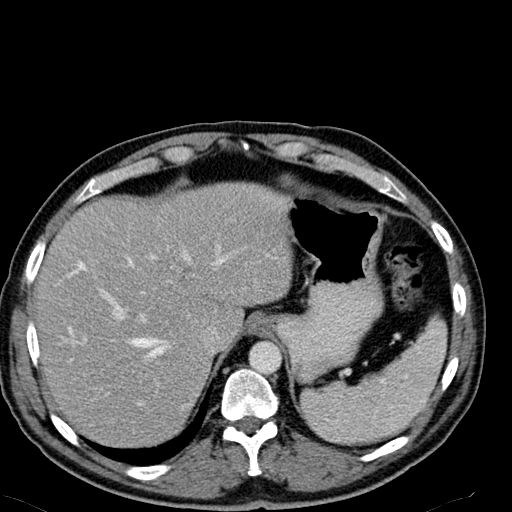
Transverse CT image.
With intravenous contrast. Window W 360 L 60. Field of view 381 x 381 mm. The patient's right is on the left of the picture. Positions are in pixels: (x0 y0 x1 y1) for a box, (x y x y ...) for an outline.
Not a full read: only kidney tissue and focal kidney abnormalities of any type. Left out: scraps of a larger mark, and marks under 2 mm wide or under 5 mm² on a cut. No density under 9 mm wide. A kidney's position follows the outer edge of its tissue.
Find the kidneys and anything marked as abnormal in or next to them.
This slice is about 4 cm above the level of the kidneys and shows no kidney.